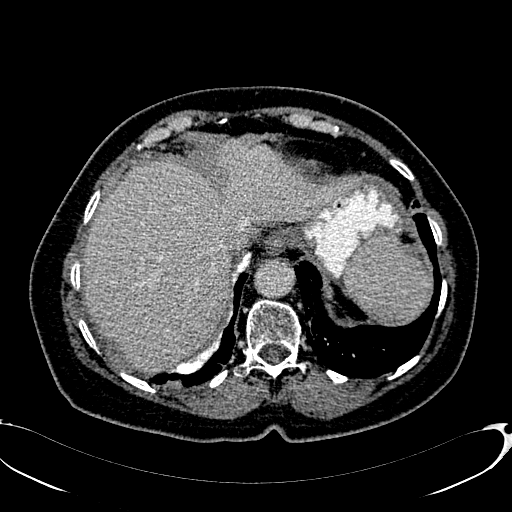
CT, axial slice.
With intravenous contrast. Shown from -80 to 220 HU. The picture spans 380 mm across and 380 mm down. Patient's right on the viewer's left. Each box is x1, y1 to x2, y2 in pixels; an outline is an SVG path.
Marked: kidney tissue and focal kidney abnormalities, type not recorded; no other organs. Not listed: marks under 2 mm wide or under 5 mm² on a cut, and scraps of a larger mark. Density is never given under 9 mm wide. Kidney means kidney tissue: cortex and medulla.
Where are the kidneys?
The slice lies above the level of the kidneys, by roughly 4 cm; no kidney tissue is cut.
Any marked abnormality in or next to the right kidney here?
No.
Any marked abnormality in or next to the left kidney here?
No.